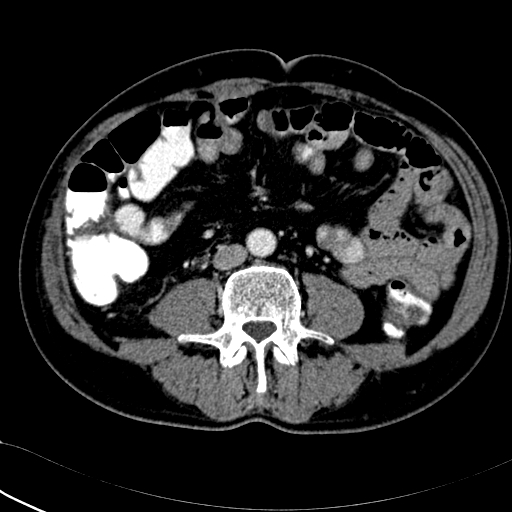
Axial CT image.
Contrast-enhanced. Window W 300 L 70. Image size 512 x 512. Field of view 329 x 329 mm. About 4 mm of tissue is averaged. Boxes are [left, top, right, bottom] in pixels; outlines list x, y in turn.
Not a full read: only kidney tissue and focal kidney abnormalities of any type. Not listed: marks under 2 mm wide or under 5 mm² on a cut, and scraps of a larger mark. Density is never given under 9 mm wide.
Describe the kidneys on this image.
This slice is less than 3 cm below the level of the kidney and shows no kidney.